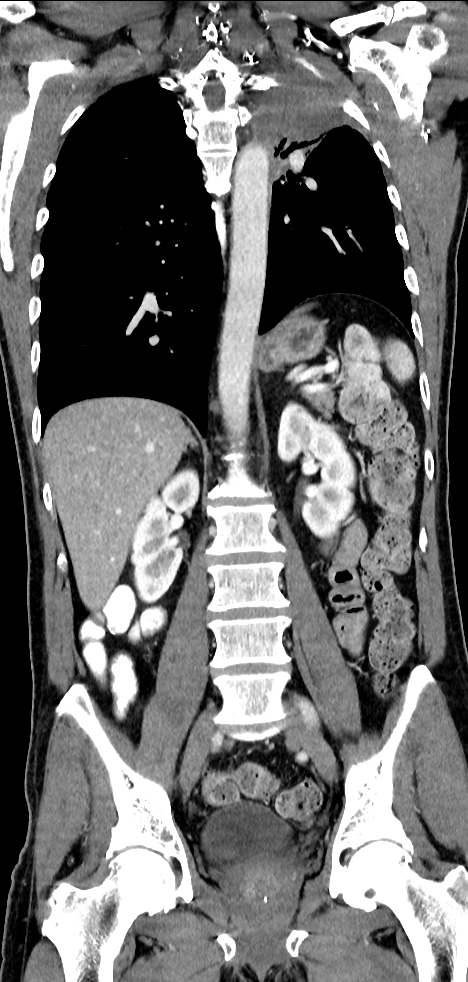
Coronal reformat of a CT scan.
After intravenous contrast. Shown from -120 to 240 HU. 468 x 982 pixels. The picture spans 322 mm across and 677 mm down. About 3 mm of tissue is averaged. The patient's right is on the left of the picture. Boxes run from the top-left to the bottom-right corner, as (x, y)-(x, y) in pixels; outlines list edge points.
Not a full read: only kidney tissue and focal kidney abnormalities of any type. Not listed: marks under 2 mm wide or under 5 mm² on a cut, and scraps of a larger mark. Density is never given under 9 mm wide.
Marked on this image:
The right renal parenchyma is at (130, 469)-(201, 606). Left kidney (276, 401)-(357, 540).